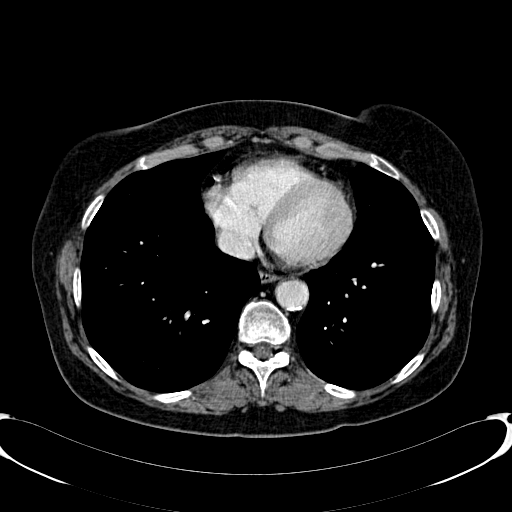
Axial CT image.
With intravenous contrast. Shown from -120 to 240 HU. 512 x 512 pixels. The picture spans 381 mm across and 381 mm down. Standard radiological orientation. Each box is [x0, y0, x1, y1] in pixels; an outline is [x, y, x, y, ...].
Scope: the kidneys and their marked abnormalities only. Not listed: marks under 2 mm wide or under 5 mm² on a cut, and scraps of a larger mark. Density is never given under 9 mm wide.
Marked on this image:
The slice lies above the level of the kidney, by about 6 cm; no kidney tissue is cut.